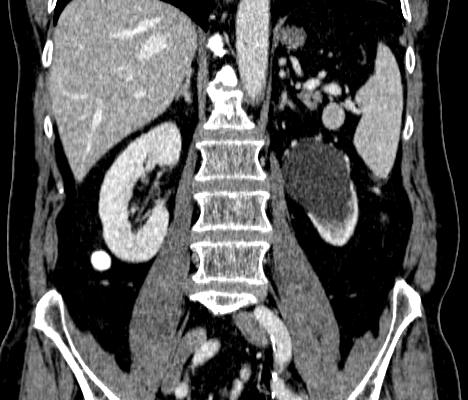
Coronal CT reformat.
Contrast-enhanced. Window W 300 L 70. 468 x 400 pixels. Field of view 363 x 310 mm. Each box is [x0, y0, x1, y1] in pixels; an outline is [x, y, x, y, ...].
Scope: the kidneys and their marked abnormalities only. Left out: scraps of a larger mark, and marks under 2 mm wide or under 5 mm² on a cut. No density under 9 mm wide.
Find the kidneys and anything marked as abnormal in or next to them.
Right kidney tissue: outline [161, 124, 172, 124, 176, 128, 180, 135, 181, 153, 177, 161, 170, 166, 162, 166, 151, 153, 147, 154, 143, 164, 143, 174, 135, 185, 128, 204, 130, 215, 127, 219, 130, 223, 130, 229, 133, 232, 139, 232, 148, 219, 152, 209, 154, 207, 165, 207, 168, 211, 169, 221, 162, 244, 154, 257, 142, 263, 131, 263, 129, 261, 123, 261, 117, 257, 104, 240, 103, 224, 100, 219, 99, 211, 101, 190, 108, 170, 113, 165, 113, 163, 122, 151, 143, 135, 155, 130]. Left kidney tissue: outline [350, 183, 354, 186, 357, 197, 357, 222, 353, 234, 348, 242, 341, 248, 336, 248, 328, 244, 322, 238, 314, 226, 311, 218, 307, 213, 311, 211, 321, 219, 326, 221, 336, 221, 339, 219, 346, 219, 350, 212, 351, 204].
No focal abnormality is marked in either kidney on this image.